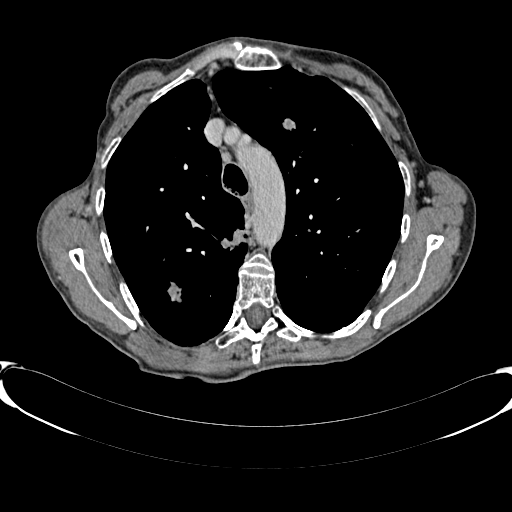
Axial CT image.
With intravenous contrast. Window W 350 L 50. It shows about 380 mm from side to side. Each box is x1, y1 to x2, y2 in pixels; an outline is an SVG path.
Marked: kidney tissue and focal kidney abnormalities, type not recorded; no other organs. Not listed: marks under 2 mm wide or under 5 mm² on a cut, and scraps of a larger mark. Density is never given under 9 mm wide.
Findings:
This slice is about 16 cm above the level of the kidneys and shows no kidney.